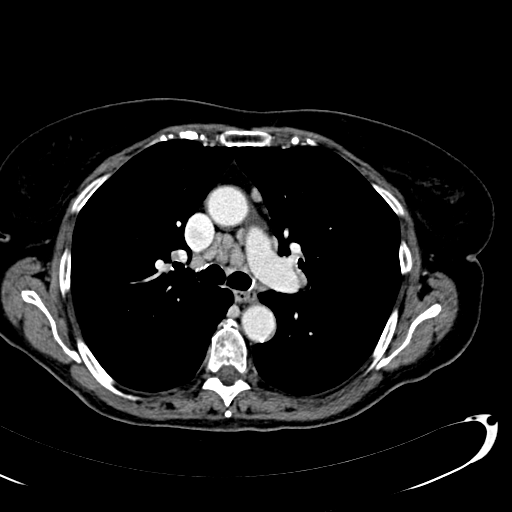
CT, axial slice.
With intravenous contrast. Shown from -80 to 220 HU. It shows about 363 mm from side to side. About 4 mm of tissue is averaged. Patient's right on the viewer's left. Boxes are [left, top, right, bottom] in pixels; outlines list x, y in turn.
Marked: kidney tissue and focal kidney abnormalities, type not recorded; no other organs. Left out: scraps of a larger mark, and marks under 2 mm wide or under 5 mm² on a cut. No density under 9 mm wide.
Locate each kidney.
This slice is roughly 16 cm above the level of the kidneys and shows no kidney.
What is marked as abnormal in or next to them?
None.